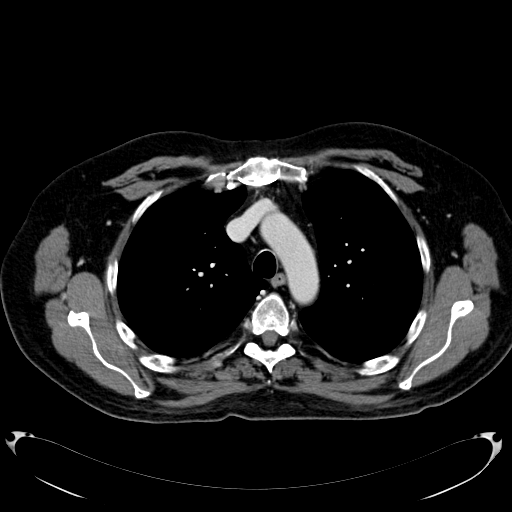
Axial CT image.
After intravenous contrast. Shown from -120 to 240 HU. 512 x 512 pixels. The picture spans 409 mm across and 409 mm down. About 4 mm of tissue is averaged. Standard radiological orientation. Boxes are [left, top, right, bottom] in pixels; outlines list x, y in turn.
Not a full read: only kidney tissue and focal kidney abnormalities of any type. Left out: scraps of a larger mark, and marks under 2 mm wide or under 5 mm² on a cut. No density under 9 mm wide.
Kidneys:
No kidney is on this slice, which lies about 18 cm above the level of the kidneys.